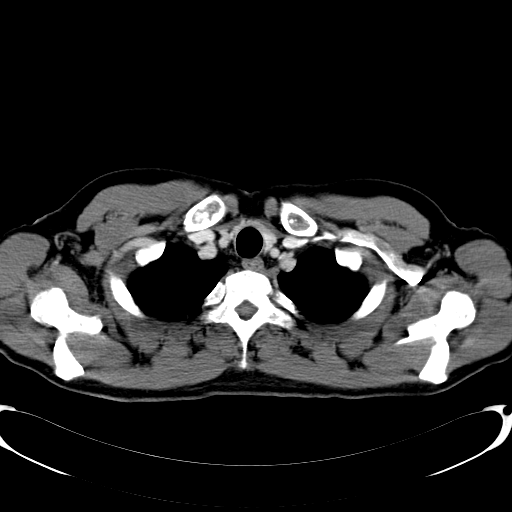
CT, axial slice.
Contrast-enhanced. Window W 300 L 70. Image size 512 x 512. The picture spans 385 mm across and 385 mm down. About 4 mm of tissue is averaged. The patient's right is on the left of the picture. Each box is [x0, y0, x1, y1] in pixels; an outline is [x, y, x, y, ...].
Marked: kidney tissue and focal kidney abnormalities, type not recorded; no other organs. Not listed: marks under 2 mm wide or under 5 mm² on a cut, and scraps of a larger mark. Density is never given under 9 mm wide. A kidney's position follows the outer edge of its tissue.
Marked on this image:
The slice lies above the level of the kidneys, by roughly 30 cm; no kidney tissue is cut.